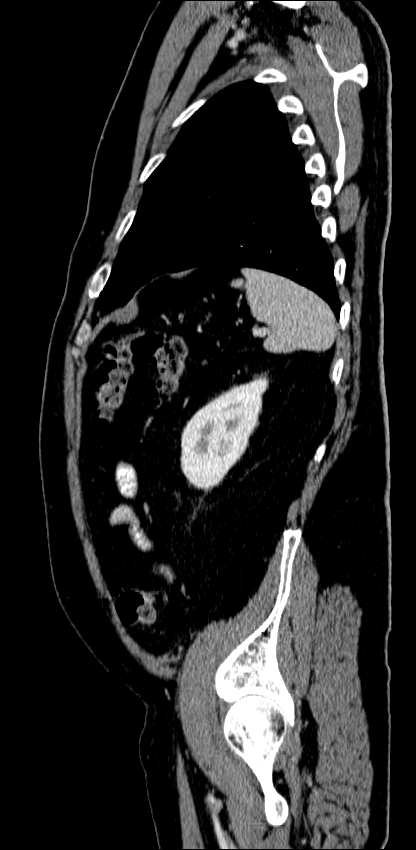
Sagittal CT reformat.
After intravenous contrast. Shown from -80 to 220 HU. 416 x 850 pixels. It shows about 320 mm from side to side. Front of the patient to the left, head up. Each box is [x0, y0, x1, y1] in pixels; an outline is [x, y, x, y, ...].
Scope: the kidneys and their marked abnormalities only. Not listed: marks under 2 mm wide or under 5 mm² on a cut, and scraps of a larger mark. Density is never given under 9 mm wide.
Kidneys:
The left renal parenchyma is at [180, 376, 270, 491].
No focal abnormality is marked in the left kidney on this image.